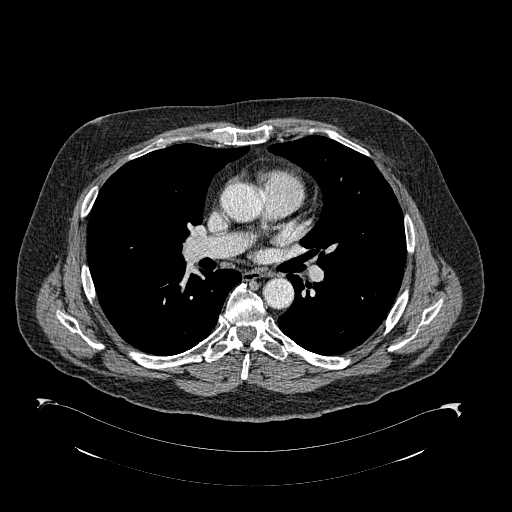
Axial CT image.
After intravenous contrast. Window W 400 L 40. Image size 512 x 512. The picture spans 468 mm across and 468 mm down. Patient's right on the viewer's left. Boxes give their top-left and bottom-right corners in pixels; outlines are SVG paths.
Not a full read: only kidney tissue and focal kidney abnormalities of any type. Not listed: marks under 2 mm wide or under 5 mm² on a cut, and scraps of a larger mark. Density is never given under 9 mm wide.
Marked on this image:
No kidney is on this slice, which lies about 14 cm above the level of the kidneys.